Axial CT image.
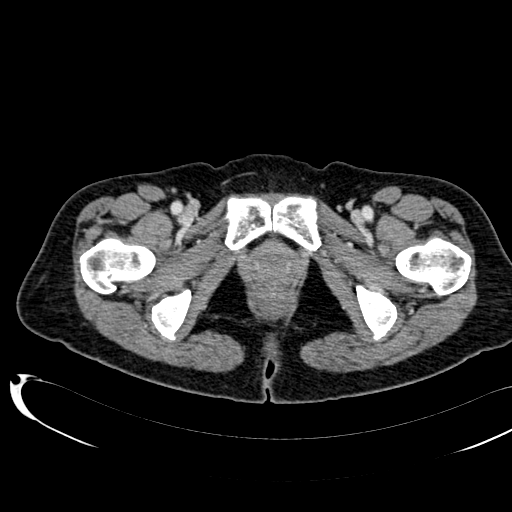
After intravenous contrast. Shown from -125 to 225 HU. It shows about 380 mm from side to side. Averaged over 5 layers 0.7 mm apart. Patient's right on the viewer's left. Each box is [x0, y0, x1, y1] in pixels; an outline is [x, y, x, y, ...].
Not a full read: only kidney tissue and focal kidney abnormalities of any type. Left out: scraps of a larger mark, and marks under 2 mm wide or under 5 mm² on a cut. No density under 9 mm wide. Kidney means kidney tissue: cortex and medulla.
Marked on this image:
This slice is about 19 cm below the level of the kidneys and shows no kidney.